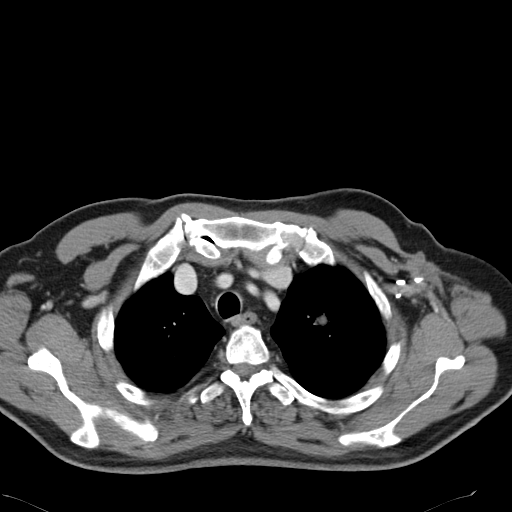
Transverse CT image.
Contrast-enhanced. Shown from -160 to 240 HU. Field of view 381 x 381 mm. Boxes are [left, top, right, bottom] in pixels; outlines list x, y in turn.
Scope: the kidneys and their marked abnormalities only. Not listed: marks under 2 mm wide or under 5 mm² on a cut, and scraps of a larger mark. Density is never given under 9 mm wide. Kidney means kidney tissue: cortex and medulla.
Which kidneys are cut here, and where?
The slice lies above the level of the kidneys, by roughly 22 cm; no kidney tissue is cut.
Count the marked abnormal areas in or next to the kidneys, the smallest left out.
None.